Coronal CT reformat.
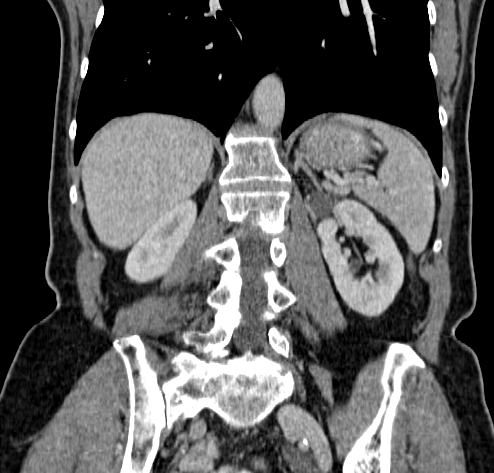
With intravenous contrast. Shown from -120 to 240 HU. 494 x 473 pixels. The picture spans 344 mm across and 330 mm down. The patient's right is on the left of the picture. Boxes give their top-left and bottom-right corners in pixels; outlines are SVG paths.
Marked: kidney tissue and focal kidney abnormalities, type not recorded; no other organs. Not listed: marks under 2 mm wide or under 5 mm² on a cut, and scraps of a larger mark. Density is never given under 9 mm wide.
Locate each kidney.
Right kidney x1=124 y1=198 x2=198 y2=284. The left renal parenchyma is at x1=316 y1=198 x2=405 y2=318.
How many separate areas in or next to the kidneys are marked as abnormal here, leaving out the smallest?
None.
No focal abnormality is marked in either kidney on this image.